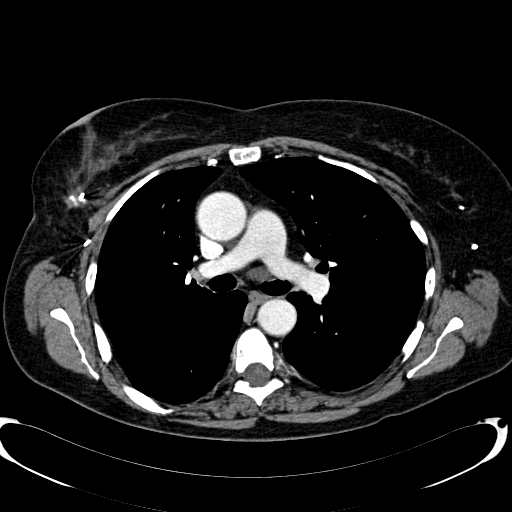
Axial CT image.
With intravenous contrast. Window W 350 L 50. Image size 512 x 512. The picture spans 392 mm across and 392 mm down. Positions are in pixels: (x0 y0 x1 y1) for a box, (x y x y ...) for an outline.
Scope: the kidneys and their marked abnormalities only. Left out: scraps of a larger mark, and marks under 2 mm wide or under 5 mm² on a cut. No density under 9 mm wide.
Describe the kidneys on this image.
The slice lies above the level of the kidneys, by about 18 cm; no kidney tissue is cut.